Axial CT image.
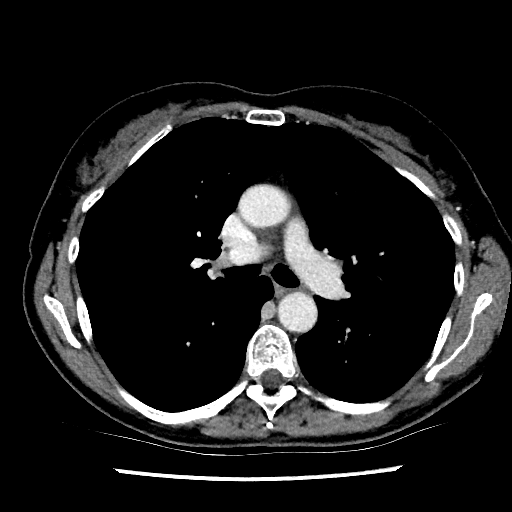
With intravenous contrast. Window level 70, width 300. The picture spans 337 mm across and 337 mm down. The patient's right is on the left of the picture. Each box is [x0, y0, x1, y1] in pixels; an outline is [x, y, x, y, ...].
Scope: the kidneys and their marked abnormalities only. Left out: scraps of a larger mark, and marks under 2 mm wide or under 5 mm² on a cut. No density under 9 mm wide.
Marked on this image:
The slice lies above the level of the kidneys, by about 16 cm; no kidney tissue is cut.